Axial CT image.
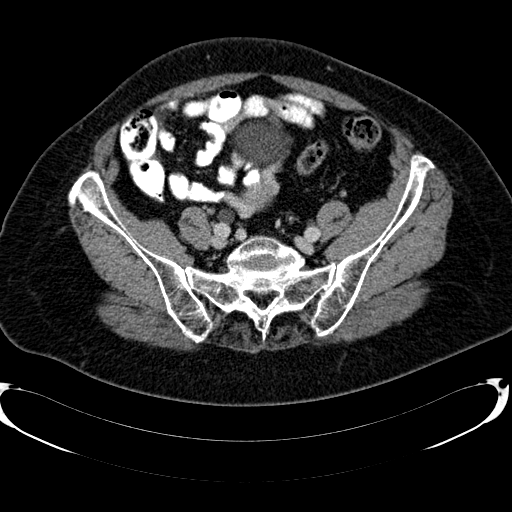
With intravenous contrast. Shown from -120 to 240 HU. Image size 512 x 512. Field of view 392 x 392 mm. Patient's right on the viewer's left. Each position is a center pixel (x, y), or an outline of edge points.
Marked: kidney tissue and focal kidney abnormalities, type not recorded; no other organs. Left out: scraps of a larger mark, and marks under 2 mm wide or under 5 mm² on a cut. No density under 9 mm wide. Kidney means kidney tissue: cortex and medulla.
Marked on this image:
The slice lies below the level of the kidneys, by about 7 cm; no kidney tissue is cut.